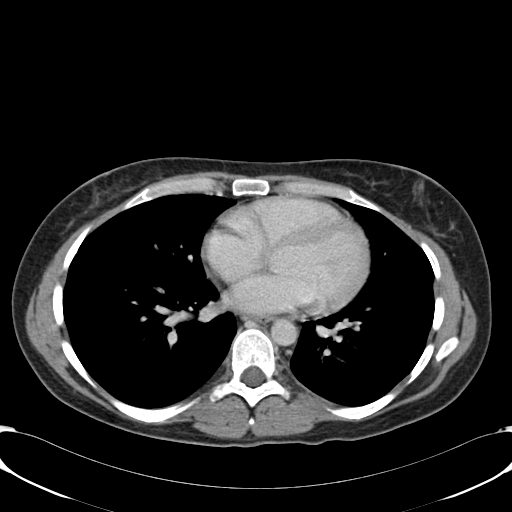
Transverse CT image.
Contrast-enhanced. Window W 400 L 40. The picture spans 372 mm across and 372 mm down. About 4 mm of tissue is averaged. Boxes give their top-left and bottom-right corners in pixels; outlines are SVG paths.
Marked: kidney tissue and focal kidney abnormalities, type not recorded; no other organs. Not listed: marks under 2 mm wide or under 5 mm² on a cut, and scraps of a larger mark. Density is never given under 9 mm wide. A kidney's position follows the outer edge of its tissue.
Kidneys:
This slice is roughly 7 cm above the level of the kidneys and shows no kidney.